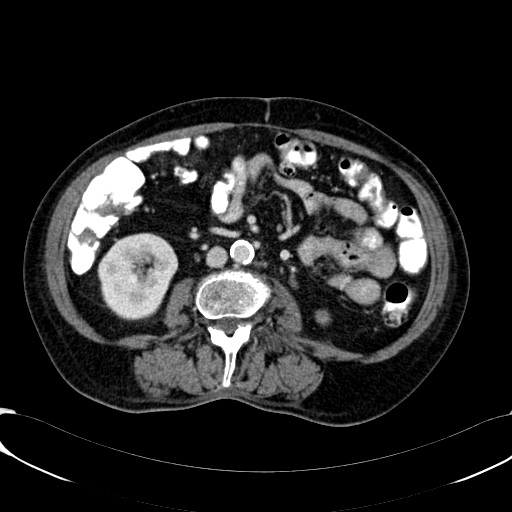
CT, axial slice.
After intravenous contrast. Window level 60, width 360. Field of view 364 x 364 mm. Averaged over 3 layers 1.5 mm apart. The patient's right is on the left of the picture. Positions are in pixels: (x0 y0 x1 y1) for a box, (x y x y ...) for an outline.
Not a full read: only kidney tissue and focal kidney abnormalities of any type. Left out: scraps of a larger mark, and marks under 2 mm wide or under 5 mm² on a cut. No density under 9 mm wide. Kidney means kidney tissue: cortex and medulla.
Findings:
Right kidney (96 232 180 320). Left kidney (314 309 330 325).
No abnormality is recorded in either kidney on this cut.